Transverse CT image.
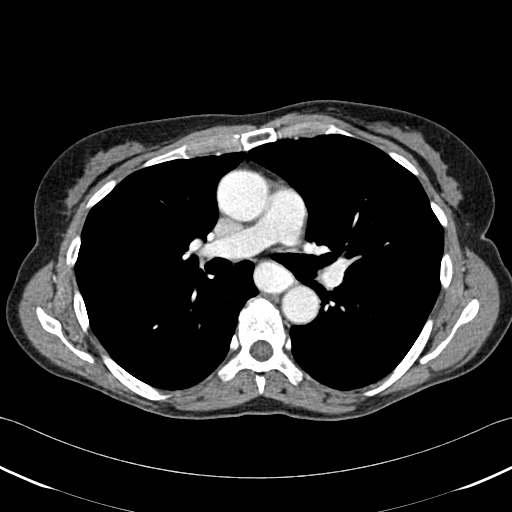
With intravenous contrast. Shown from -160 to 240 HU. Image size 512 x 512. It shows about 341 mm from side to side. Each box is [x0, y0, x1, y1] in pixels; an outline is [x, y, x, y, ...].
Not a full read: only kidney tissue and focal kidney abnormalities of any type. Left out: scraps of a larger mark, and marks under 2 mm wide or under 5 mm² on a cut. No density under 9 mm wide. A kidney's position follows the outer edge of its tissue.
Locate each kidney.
No kidney is on this slice, which lies about 12 cm above the level of the kidneys.
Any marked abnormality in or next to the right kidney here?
No.
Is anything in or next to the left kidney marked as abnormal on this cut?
No.